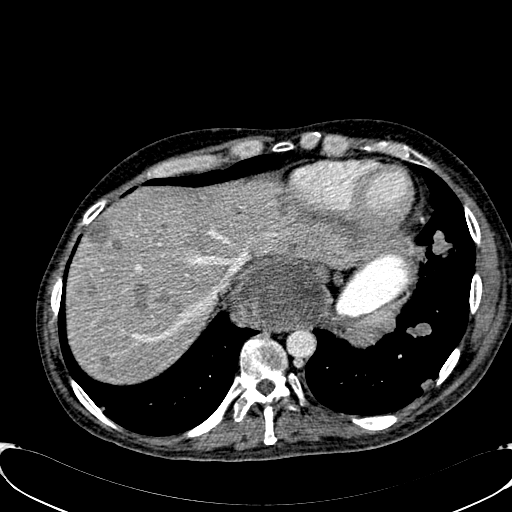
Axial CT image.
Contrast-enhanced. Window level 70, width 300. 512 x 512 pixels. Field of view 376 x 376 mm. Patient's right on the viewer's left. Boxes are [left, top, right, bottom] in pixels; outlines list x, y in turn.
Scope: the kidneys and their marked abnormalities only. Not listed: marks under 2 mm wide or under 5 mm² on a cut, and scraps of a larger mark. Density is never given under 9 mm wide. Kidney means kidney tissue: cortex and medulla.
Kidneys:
This slice is about 6 cm above the level of the kidneys and shows no kidney.